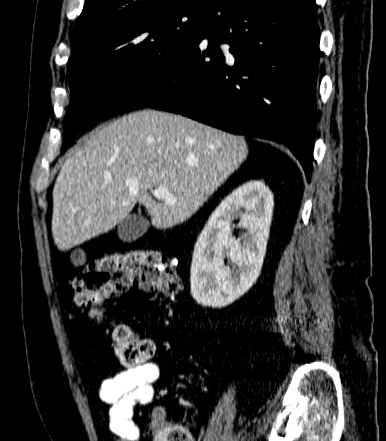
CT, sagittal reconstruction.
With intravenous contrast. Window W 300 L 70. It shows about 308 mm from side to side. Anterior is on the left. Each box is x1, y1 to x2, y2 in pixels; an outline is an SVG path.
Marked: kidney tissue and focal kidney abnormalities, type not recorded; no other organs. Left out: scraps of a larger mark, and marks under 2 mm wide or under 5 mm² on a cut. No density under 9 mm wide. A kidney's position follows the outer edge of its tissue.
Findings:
Right kidney tissue: outline M250 180H261L268 186L272 192L274 199L272 223L269 228L267 246L265 247L264 259L259 276L252 287L249 289V291L229 306H224L222 308H210L208 306H200L195 302L190 291V269L192 267L195 243L203 230L204 225L208 221L209 216L218 206L220 201L233 190H235L238 186Z.
No lesion is recorded in the right kidney on this cut.